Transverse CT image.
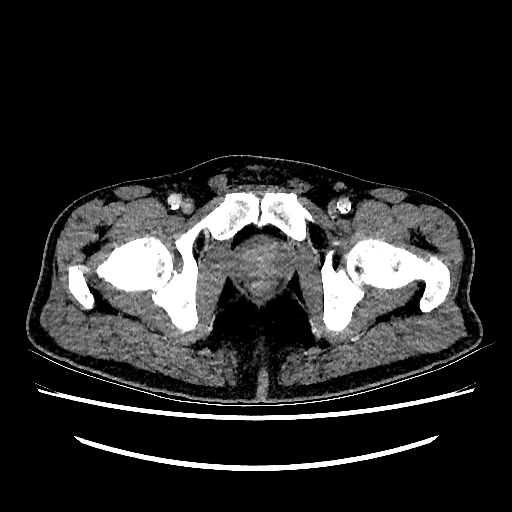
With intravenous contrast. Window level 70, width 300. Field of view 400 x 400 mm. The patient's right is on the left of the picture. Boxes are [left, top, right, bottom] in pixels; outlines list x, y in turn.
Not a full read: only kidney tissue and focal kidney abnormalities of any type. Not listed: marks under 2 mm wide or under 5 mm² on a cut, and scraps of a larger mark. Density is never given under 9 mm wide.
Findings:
No kidney is on this slice, which lies about 18 cm below the level of the kidneys.